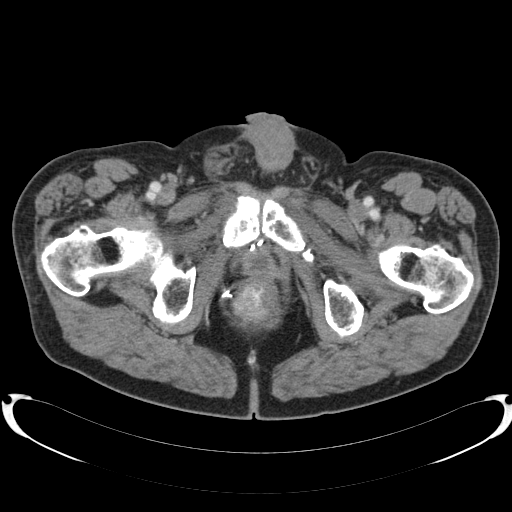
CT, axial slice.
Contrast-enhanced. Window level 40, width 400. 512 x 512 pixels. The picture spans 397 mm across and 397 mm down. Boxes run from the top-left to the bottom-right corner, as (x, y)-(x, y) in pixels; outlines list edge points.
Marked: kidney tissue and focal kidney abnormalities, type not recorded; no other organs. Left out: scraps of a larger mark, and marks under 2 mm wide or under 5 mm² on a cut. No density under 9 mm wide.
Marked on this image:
No kidney is on this slice, which lies about 19 cm below the level of the kidneys.